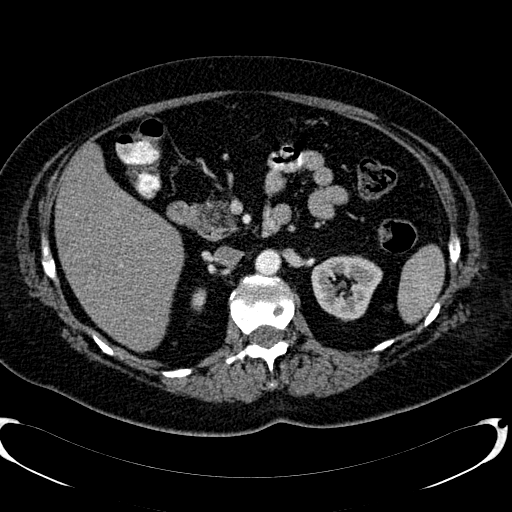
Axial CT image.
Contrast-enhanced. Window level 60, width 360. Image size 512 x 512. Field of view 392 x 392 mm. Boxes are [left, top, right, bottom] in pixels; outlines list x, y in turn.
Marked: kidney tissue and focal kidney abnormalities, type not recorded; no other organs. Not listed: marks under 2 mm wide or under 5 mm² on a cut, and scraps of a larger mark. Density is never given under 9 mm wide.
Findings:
Right kidney tissue: outline [198, 291, 204, 291, 206, 294, 206, 303, 204, 305, 203, 309, 200, 311, 196, 310, 192, 304, 192, 300, 195, 294]. Left kidney tissue: outline [340, 257, 358, 257, 377, 265, 383, 272, 383, 277, 379, 285, 373, 292, 370, 304, 366, 312, 360, 318, 355, 320, 343, 320, 341, 318, 334, 317, 324, 311, 316, 298, 311, 282, 312, 272, 316, 266, 329, 259]; the slice crosses its upper pole.
No abnormality is recorded in either kidney on this cut.